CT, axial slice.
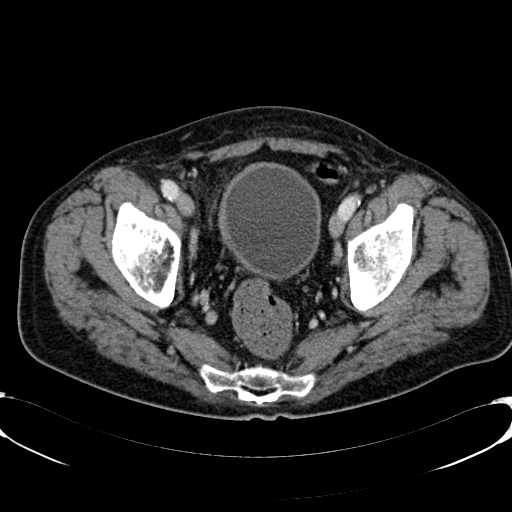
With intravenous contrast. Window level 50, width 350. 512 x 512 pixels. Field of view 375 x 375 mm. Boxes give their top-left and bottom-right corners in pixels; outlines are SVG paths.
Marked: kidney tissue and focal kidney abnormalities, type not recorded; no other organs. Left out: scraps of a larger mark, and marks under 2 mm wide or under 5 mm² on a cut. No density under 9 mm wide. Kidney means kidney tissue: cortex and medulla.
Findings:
The slice lies below the level of the kidneys, by about 14 cm; no kidney tissue is cut.